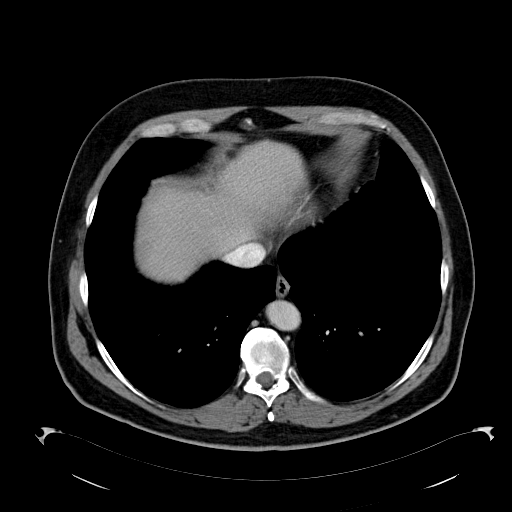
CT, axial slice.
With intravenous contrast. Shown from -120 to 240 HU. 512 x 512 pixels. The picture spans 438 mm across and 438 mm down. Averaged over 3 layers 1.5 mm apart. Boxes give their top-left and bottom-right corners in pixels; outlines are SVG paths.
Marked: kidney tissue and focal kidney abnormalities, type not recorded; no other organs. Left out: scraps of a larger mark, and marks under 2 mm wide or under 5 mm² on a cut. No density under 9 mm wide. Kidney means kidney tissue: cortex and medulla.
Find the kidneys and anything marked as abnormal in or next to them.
This slice is roughly 7 cm above the level of the kidneys and shows no kidney.